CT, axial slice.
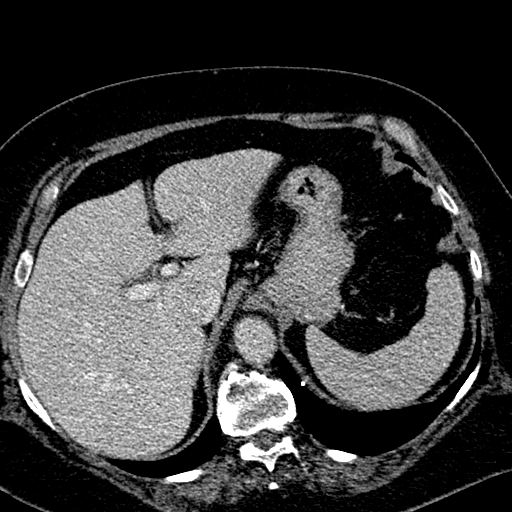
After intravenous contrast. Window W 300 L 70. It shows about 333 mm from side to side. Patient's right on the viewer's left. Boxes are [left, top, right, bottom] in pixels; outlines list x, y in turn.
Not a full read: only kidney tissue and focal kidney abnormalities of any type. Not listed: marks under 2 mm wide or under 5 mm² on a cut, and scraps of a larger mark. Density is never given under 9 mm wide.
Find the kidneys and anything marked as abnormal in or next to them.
No kidney is on this slice, which lies less than 3 cm above the level of the kidneys.